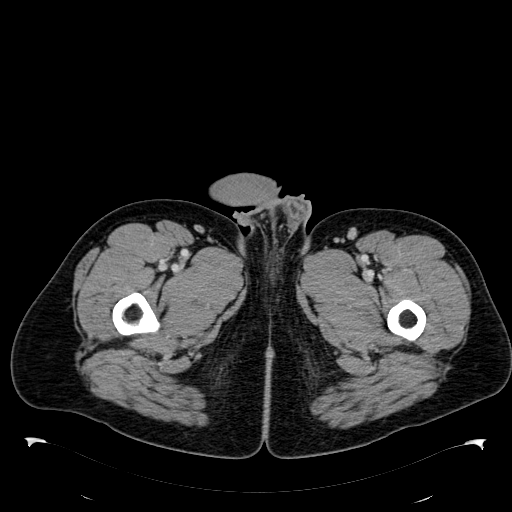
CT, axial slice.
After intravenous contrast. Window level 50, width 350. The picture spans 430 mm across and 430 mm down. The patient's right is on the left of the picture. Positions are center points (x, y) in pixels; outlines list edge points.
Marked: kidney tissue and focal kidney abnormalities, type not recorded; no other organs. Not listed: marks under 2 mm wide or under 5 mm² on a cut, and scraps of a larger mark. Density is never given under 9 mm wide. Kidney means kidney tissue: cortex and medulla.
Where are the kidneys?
No kidney is on this slice, which lies roughly 30 cm below the level of the kidneys.
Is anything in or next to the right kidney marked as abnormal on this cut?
No.
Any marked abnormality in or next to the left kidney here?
No.